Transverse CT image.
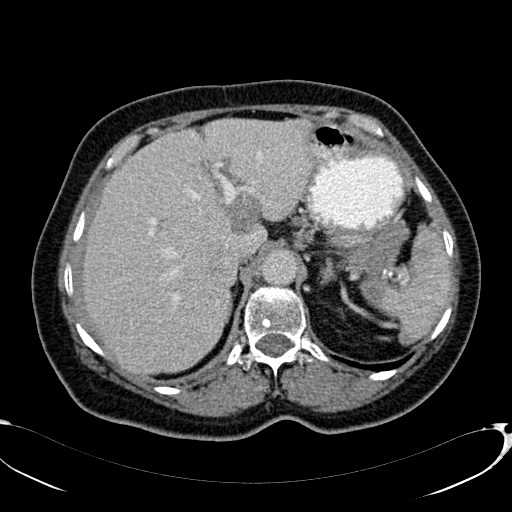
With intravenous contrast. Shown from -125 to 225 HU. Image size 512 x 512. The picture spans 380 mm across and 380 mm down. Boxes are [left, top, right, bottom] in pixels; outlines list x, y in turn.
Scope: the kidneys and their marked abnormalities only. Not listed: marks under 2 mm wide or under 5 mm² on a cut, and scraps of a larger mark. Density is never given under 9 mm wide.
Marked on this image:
The slice lies above the level of the kidneys, by less than 3 cm; no kidney tissue is cut.